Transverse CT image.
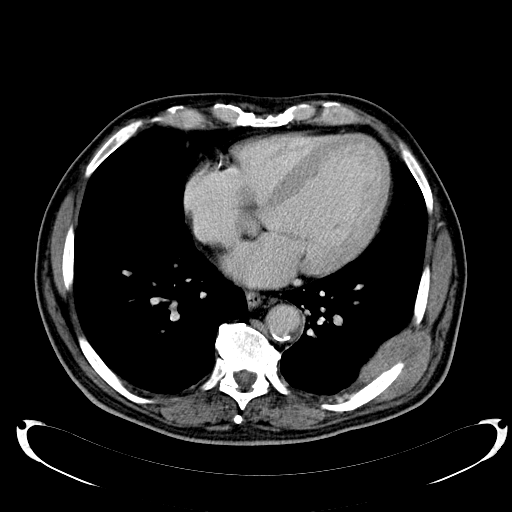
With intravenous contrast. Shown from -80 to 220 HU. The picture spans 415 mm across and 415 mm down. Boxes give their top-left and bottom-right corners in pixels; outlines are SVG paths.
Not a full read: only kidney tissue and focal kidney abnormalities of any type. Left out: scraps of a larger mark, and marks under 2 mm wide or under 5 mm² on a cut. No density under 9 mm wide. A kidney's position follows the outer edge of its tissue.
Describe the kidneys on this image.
This slice is roughly 12 cm above the level of the kidneys and shows no kidney.